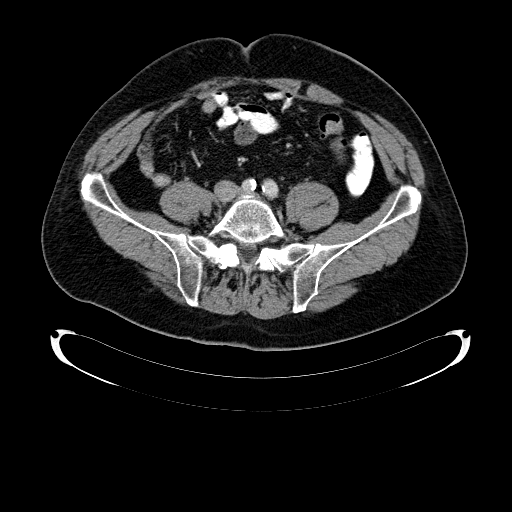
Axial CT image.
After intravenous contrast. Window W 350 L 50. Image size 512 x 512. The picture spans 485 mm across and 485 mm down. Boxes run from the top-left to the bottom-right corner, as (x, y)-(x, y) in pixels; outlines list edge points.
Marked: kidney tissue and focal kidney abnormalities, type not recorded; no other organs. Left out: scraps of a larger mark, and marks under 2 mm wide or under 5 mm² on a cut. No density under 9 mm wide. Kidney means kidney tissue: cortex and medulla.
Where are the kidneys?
This slice is about 4 cm below the level of the kidneys and shows no kidney.
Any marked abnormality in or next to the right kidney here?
No.
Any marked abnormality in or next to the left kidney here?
No.